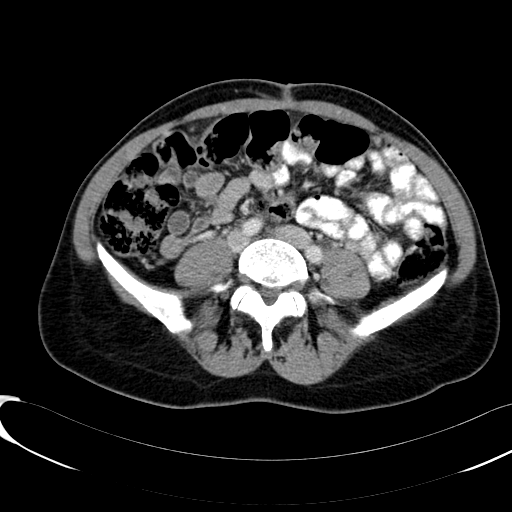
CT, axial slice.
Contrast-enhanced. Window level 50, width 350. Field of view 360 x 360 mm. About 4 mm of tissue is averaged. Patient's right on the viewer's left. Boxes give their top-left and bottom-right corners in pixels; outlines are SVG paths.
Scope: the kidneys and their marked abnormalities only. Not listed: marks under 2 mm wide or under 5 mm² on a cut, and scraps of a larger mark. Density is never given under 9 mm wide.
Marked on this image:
No kidney is on this slice, which lies roughly 3 cm below the level of the kidneys.